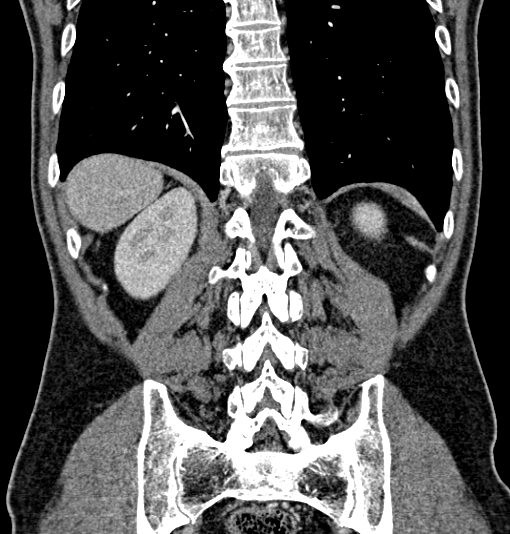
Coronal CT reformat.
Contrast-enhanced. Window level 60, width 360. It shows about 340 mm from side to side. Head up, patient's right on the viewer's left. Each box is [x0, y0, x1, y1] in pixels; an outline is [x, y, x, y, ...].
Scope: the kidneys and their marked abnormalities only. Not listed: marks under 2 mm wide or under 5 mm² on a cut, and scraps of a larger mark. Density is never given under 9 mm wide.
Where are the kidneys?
Right kidney tissue: [112, 187, 198, 299]. The left renal parenchyma is at [353, 202, 386, 237].
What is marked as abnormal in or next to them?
No lesion is recorded in either kidney on this cut.